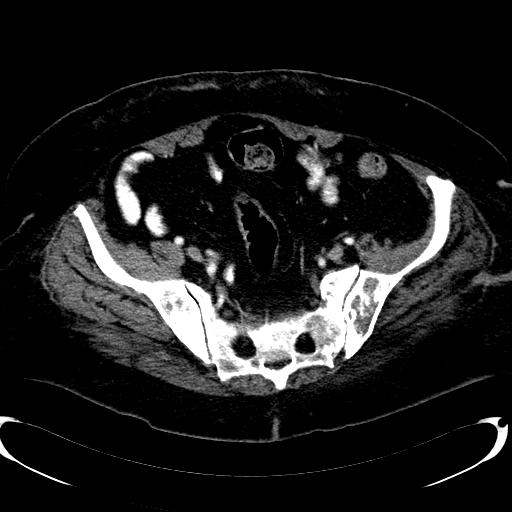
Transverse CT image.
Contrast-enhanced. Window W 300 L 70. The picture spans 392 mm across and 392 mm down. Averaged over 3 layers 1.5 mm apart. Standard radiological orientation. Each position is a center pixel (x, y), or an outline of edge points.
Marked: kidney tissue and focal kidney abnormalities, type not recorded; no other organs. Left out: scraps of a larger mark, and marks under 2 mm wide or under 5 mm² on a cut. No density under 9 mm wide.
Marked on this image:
No kidney is on this slice, which lies roughly 11 cm below the level of the kidneys.